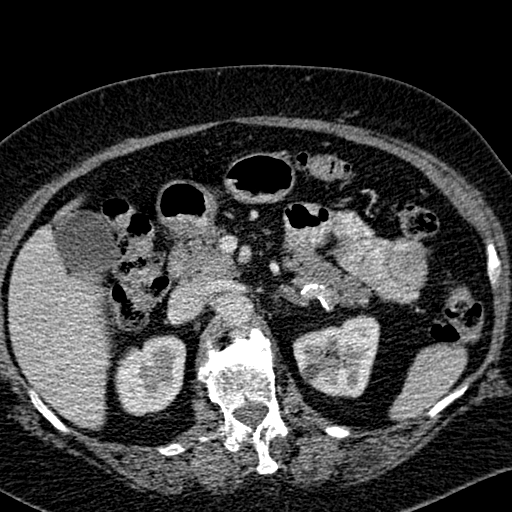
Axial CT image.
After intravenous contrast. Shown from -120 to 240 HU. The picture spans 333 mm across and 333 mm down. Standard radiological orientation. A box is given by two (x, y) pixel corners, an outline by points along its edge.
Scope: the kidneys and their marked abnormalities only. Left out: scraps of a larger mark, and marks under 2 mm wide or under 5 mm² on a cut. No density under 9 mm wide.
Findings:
Right kidney tissue: (115, 335)-(188, 417), cut through its upper pole. Left kidney tissue: outline (355, 317) (374, 318) (377, 321) (378, 325) (380, 326) (380, 337) (378, 338) (377, 354) (375, 355) (374, 364) (372, 365) (369, 383) (364, 388) (364, 391) (357, 397) (349, 397) (348, 395) (326, 394) (325, 392) (320, 391) (316, 387) (312, 386) (311, 382) (320, 373) (320, 366) (318, 364) (312, 363) (300, 370) (300, 368) (298, 367) (297, 359) (295, 358) (294, 354) (294, 343) (301, 335) (323, 331) (324, 329) (328, 329) (329, 327) (339, 329) (347, 320) (350, 320) (351, 318); the slice crosses its upper pole.
- The left kidney has a focal abnormality of 15 x 11 mm, posteromedial part, at (299, 362)-(321, 384); attenuation near 20 HU, hypodense to the adjacent parenchyma (95 HU).
The right kidney shows no marked focal abnormality here.